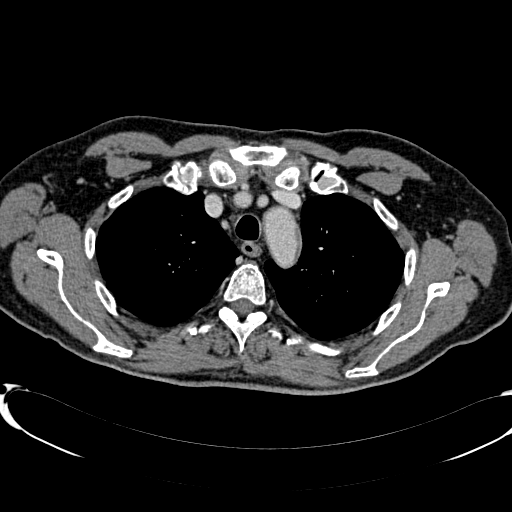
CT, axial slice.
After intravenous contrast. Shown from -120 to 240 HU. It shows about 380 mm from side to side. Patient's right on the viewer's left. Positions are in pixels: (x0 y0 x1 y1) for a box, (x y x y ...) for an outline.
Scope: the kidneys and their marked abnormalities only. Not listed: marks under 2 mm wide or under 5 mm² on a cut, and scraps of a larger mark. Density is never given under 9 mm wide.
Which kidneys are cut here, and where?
This slice is about 26 cm above the level of the kidney and shows no kidney.
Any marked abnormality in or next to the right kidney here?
No.
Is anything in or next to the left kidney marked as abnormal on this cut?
No.